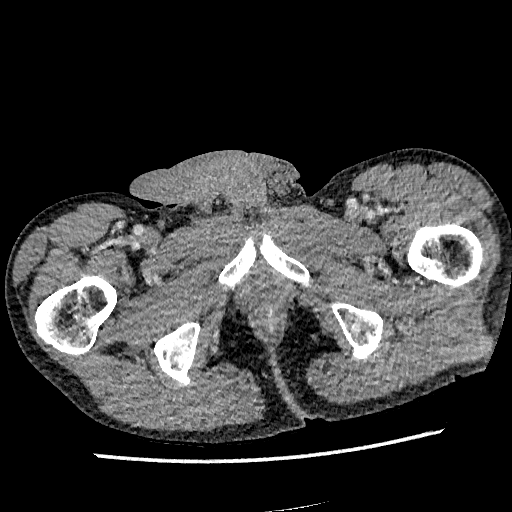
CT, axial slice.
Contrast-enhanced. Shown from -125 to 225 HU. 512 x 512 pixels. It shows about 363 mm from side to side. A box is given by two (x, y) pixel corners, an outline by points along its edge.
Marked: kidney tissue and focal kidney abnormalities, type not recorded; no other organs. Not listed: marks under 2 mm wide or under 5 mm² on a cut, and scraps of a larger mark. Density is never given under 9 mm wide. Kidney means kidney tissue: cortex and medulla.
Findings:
The slice lies below the level of the kidneys, by about 19 cm; no kidney tissue is cut.